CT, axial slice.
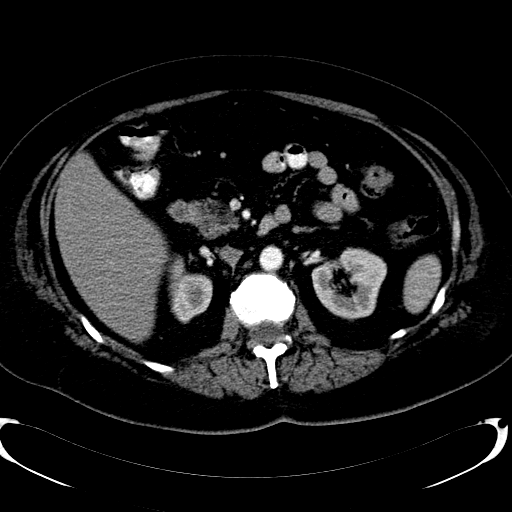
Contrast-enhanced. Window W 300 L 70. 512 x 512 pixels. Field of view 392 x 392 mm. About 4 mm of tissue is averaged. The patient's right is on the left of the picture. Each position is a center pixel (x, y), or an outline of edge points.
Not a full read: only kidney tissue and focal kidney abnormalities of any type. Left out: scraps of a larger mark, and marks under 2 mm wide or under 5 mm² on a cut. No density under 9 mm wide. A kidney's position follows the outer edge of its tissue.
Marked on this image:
Right kidney tissue: outline (177, 257) (182, 257) (184, 259) (184, 268) (189, 273) (201, 274) (207, 277) (213, 285) (212, 296) (208, 308) (202, 313) (195, 315) (188, 322) (182, 322) (177, 318) (173, 310) (171, 301) (171, 270) (173, 263). Left kidney tissue: outline (347, 249) (363, 249) (374, 255) (379, 256) (386, 264) (387, 276) (377, 294) (375, 309) (370, 315) (366, 317) (345, 318) (338, 316) (328, 310) (319, 299) (312, 281) (312, 273) (315, 268) (318, 266) (330, 265) (332, 267) (333, 275) (330, 280) (331, 287) (339, 294) (349, 298) (357, 290) (357, 286) (353, 280) (353, 275) (339, 263) (341, 255).
No abnormality is recorded in either kidney on this cut.